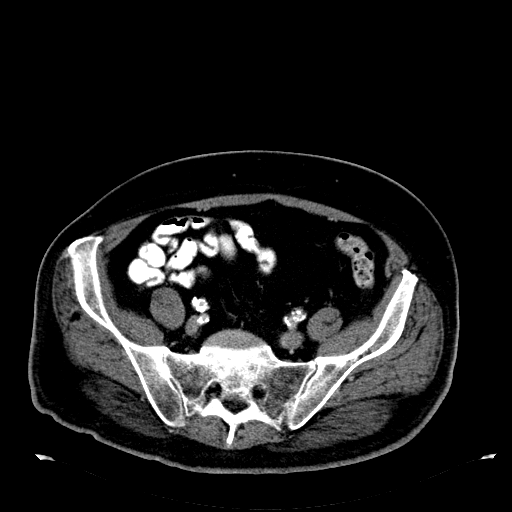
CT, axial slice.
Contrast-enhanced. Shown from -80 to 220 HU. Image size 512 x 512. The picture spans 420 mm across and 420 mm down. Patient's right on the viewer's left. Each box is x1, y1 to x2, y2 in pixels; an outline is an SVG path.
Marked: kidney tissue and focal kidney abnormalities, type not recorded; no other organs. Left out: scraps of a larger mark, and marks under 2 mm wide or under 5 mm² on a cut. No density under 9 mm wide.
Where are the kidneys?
The slice lies below the level of the kidneys, by roughly 11 cm; no kidney tissue is cut.
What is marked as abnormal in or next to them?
None.